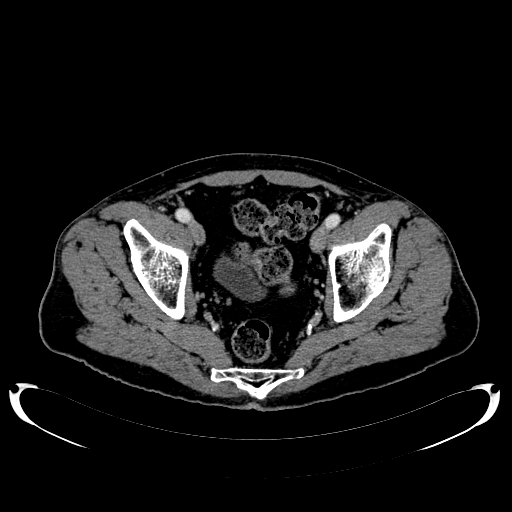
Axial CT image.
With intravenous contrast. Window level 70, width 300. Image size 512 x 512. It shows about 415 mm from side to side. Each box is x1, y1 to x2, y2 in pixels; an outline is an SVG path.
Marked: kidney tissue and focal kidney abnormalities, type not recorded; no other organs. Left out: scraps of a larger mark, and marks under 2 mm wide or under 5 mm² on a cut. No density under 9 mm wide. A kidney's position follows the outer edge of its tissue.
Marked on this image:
The slice lies below the level of the kidneys, by roughly 15 cm; no kidney tissue is cut.